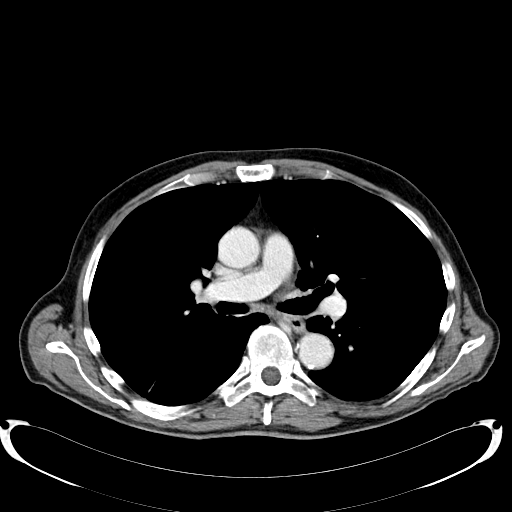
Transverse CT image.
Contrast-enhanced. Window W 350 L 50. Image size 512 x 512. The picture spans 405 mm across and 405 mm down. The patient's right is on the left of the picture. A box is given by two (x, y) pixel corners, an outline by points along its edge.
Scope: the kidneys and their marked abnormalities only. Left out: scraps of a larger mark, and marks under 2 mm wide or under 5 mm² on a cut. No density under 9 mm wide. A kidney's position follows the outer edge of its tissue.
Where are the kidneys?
This slice is roughly 17 cm above the level of the kidney and shows no kidney.
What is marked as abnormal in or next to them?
None.